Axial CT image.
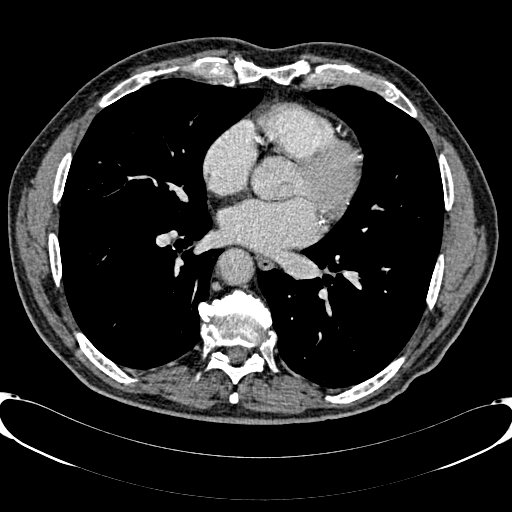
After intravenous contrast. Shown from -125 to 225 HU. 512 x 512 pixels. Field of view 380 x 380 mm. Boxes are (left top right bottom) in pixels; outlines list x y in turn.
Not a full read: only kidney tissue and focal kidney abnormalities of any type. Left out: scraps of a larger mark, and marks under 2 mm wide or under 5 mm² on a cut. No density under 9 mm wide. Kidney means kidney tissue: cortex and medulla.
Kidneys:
No kidney is on this slice, which lies about 11 cm above the level of the kidneys.